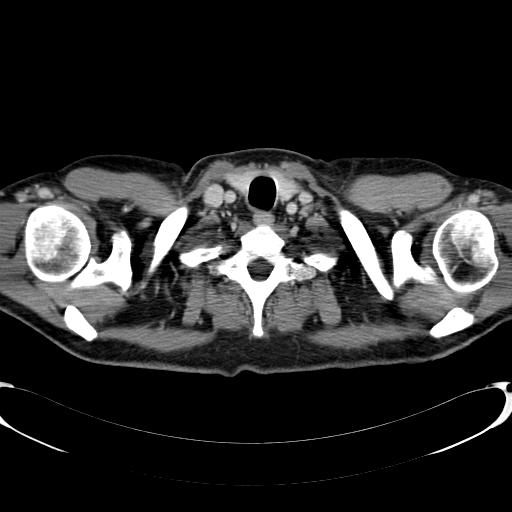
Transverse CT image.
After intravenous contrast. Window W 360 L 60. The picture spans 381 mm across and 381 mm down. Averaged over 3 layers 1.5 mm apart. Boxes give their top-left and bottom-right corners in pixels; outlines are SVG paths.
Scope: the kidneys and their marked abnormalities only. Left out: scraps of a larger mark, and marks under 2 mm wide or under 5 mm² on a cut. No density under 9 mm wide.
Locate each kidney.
This slice is roughly 24 cm above the level of the kidneys and shows no kidney.
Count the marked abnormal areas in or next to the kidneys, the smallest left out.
None.